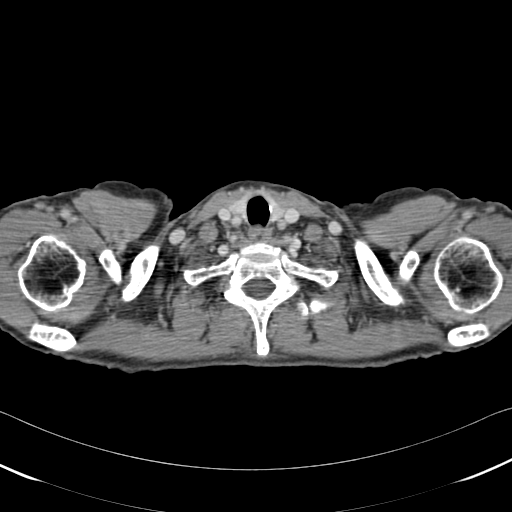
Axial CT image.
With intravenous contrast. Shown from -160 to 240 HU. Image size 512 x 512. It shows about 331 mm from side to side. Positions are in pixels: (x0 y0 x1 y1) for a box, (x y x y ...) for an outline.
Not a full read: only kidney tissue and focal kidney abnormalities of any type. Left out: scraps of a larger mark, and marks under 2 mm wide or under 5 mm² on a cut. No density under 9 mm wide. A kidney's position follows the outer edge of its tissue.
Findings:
This slice is roughly 25 cm above the level of the kidneys and shows no kidney.